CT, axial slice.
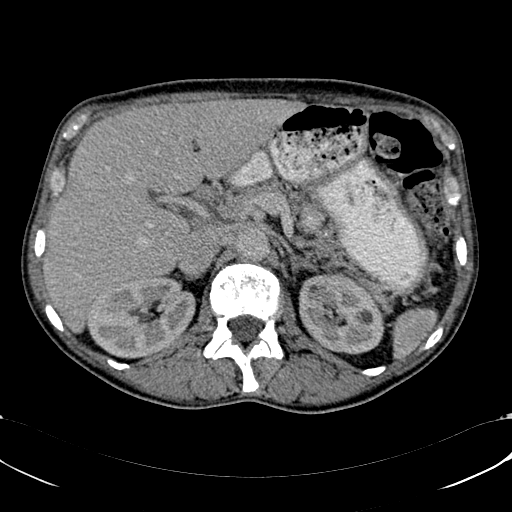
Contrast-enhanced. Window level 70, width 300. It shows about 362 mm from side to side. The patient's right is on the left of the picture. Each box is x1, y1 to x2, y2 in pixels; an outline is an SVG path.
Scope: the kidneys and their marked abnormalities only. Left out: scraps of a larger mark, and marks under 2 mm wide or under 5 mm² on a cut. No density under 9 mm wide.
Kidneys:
Right kidney tissue: outline M151 278H171L178 280L182 285V290L185 292L188 291L193 295L195 299V312L191 321L183 334L178 339L167 348L154 354H150L139 358H121L108 353L96 343L91 334L89 327V310L92 303L101 293L108 288L131 281Z. Left kidney tissue: outline M331 274L350 280L360 286L371 298L380 312L384 321V334L380 344L371 350V352L352 354L331 351L316 342L309 335L304 327L299 314V299L302 285L313 276Z, cut through its upper pole.
12 x 10 mm abnormality of the left kidney, lateral part, at x1=356 y1=309 x2=374 y2=326; about 15 HU inside, darker than the nearby kidney tissue (about 100 HU).
No abnormality is recorded in the right kidney on this cut.